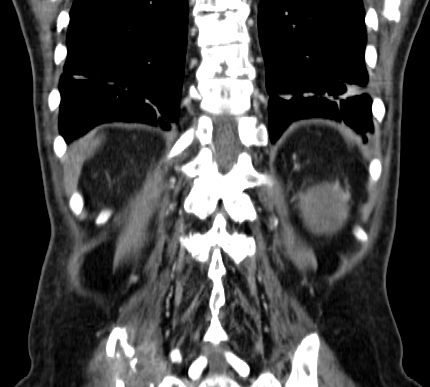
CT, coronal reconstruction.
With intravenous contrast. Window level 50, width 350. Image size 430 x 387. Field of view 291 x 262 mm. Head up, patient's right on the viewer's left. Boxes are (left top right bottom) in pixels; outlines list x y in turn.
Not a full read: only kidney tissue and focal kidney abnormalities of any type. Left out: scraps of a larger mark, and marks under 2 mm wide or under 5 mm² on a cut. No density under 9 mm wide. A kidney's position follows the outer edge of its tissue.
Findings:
The right kidney is not seen on this cut. No left kidney tissue is outlined on this cut, only the focal lesion.
Focal lesion of the left kidney, 3.6 x 3.4 cm, at (298 183 351 235); attenuation near 35 HU.